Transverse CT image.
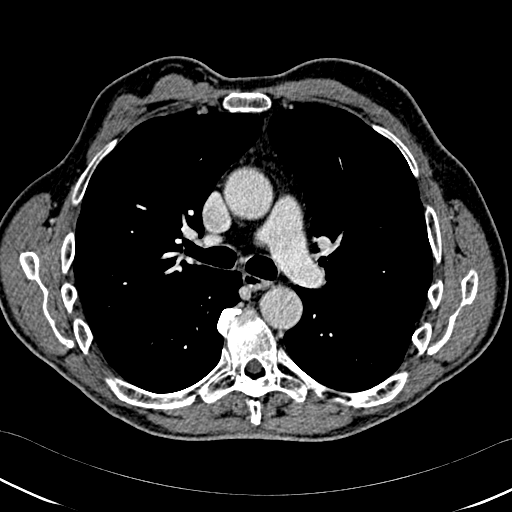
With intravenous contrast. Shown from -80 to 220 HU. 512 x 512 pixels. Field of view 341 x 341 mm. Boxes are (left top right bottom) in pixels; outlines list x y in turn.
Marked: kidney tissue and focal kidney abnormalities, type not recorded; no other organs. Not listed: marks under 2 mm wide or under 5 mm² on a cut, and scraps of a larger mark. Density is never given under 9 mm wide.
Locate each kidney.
This slice is roughly 15 cm above the level of the kidneys and shows no kidney.
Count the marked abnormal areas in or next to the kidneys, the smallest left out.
None.